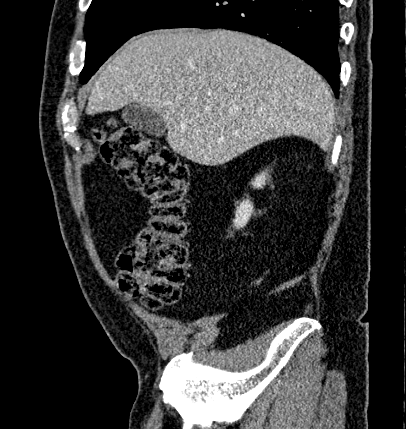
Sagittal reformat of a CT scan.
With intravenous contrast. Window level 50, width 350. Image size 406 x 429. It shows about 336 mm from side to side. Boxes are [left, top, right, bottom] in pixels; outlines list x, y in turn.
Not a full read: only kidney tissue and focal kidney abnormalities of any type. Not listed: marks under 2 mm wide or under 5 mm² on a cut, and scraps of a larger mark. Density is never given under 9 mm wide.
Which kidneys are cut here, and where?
Right kidney tissue: in two parts, outline [244, 200, 248, 200, 251, 204, 250, 219, 245, 226, 238, 227, 234, 225, 234, 218, 236, 211] and [254, 172, 269, 188].
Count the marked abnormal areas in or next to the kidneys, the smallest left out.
None.
The right kidney shows no marked abnormality here.